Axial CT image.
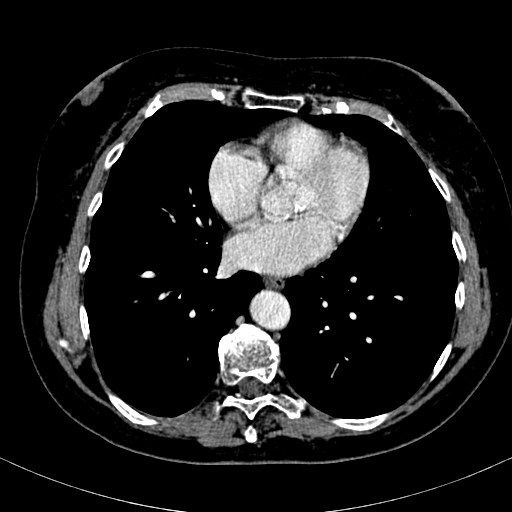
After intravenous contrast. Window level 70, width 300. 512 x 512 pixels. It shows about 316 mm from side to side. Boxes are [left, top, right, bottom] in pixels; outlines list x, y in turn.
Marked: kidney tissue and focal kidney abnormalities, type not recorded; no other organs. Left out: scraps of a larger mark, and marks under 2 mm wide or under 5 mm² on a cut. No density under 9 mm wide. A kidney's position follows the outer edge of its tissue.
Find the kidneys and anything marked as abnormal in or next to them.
The slice lies above the level of the kidneys, by about 4 cm; no kidney tissue is cut.